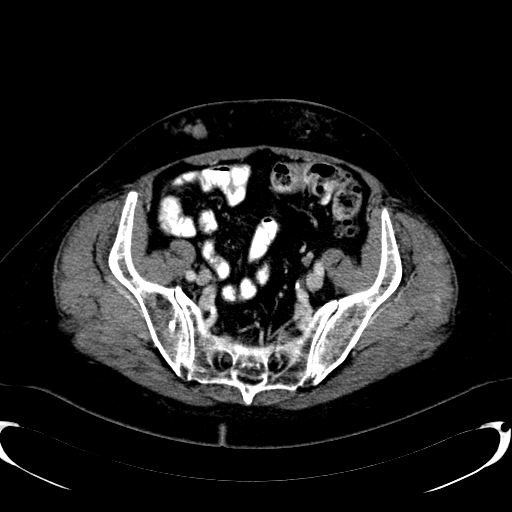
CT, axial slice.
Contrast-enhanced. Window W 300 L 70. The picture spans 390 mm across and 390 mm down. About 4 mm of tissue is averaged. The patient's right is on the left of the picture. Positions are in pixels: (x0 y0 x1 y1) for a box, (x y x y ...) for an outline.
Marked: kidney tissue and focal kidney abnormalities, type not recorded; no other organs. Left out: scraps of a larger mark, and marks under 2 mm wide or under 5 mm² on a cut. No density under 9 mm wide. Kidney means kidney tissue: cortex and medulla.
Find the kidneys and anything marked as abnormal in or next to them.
The slice lies below the level of the kidney, by about 9 cm; no kidney tissue is cut.